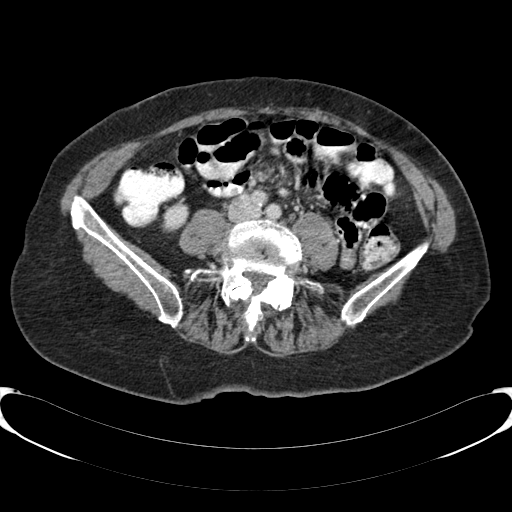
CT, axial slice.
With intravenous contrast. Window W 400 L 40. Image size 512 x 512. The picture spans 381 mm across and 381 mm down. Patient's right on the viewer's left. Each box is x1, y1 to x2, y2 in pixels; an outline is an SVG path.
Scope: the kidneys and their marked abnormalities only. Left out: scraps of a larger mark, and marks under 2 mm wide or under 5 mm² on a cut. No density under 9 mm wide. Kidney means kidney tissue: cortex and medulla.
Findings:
The right renal parenchyma is at x1=162 y1=204 x2=190 y2=230; the slice crosses its lower pole. No left kidney on this image.
No focal abnormality is marked in the right kidney on this image.